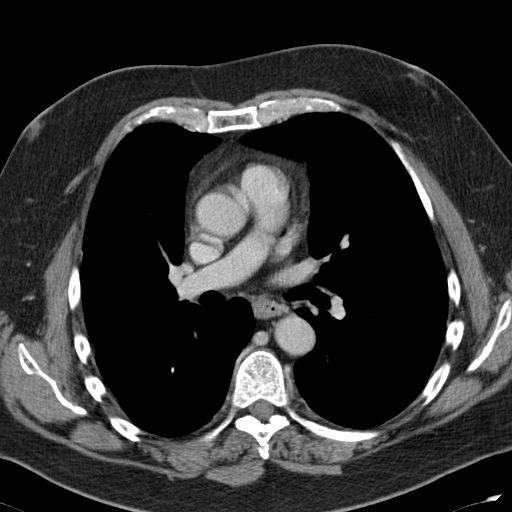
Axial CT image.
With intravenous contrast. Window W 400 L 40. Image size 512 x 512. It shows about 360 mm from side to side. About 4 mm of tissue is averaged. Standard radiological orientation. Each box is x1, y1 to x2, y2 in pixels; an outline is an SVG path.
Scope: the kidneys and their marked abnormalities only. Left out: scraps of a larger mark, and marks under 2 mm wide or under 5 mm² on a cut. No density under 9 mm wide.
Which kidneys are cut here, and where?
The slice lies above the level of the kidneys, by about 14 cm; no kidney tissue is cut.
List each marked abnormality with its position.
None.